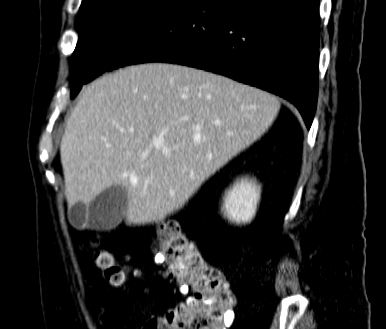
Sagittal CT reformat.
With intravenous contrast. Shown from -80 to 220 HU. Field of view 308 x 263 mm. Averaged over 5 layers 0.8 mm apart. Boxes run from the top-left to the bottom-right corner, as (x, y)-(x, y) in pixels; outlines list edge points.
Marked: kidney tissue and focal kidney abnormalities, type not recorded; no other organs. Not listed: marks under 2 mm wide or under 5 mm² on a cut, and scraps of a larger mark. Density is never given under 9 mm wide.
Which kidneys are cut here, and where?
The right renal parenchyma is at (220, 176)-(262, 225).
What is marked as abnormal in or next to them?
No focal abnormality is marked in the right kidney on this image.